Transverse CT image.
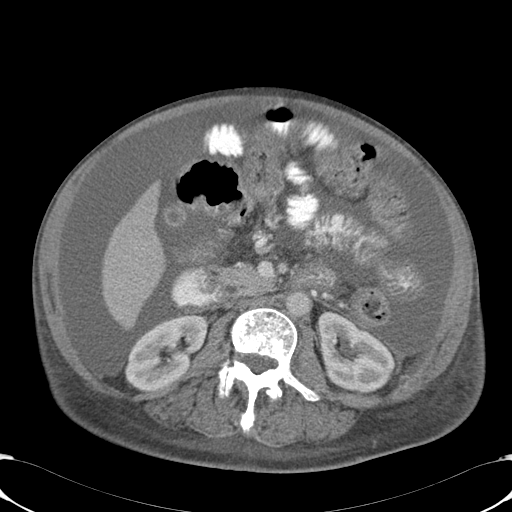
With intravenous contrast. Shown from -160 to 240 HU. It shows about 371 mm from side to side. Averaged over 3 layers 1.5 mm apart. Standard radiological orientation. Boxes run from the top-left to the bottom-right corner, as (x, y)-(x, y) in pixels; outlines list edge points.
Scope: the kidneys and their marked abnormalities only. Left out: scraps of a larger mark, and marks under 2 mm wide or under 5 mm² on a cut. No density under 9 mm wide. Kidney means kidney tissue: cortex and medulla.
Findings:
Right kidney tissue: (124, 314)-(209, 395), at the level of its interpolar region. Left kidney (316, 310)-(397, 393).
No focal abnormality is marked in either kidney on this image.